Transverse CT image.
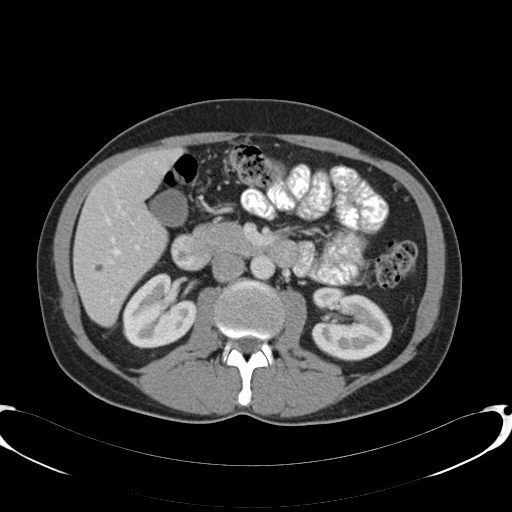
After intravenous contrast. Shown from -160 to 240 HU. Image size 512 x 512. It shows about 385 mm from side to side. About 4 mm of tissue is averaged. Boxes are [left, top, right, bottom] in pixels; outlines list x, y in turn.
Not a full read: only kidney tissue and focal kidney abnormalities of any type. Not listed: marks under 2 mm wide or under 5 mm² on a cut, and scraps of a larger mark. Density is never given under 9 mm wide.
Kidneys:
Right kidney tissue: [121, 272, 199, 350], cut through its mid portion. The left renal parenchyma is at [311, 286, 394, 362], cut through its mid portion.
No lesion is recorded in either kidney on this cut.